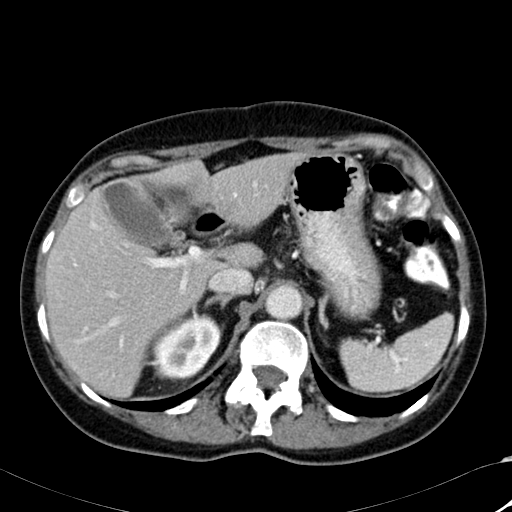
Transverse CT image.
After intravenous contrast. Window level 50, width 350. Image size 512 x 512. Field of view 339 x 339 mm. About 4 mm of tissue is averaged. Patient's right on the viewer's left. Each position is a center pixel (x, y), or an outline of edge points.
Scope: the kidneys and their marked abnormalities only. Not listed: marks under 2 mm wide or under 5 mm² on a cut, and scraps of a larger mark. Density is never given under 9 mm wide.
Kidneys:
Right kidney tissue: outline (201, 316) (210, 319) (217, 326) (220, 333) (220, 339) (215, 352) (214, 351) (211, 354) (204, 366) (199, 371) (188, 377) (178, 378) (170, 376) (160, 370) (157, 366) (156, 359) (157, 343) (168, 331) (176, 328) (184, 321) (192, 317), cut through its upper pole. The left kidney is not seen on this cut.